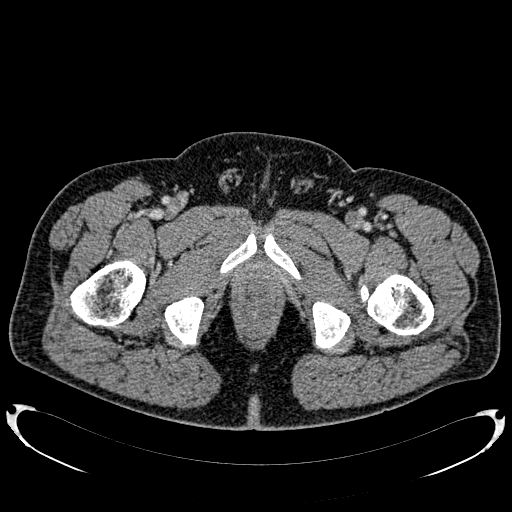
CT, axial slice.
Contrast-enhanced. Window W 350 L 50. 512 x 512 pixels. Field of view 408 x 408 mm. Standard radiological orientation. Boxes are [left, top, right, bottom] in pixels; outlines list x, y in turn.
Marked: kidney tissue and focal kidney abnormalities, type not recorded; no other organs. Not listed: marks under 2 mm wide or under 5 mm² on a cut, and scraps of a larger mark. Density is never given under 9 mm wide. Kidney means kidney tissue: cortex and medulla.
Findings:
The slice lies below the level of the kidneys, by about 19 cm; no kidney tissue is cut.